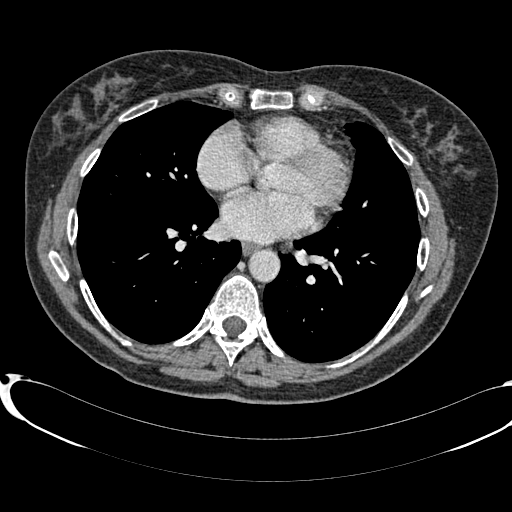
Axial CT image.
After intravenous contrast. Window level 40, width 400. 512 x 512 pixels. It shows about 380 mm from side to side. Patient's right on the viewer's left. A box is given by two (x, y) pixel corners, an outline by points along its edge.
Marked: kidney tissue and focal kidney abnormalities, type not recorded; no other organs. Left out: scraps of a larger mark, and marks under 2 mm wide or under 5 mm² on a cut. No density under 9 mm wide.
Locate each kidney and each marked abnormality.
This slice is roughly 13 cm above the level of the kidneys and shows no kidney.